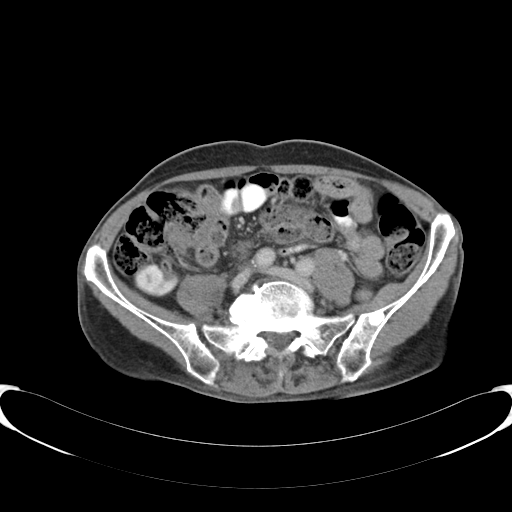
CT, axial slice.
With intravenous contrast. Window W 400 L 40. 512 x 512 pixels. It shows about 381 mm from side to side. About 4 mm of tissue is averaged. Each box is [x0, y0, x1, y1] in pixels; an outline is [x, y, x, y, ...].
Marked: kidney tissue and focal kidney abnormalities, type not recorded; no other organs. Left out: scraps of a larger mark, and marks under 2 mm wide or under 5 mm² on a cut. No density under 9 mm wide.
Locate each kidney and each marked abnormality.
The slice lies below the level of the kidneys, by about 3 cm; no kidney tissue is cut.